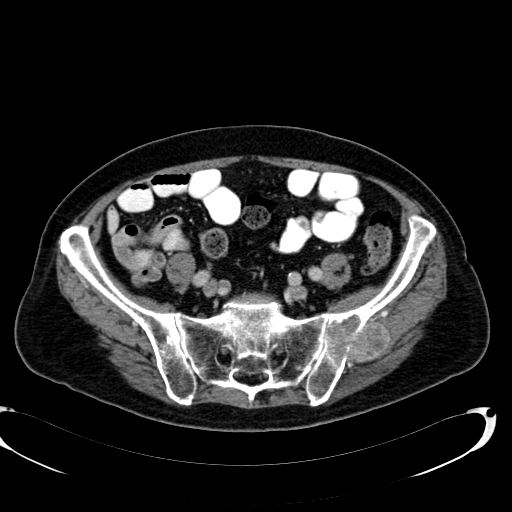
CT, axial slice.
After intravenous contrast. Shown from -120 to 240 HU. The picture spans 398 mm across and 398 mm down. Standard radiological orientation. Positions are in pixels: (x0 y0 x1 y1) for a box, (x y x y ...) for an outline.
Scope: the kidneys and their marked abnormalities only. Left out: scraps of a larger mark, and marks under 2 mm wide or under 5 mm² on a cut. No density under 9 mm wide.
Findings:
No kidney is on this slice, which lies roughly 9 cm below the level of the kidneys.